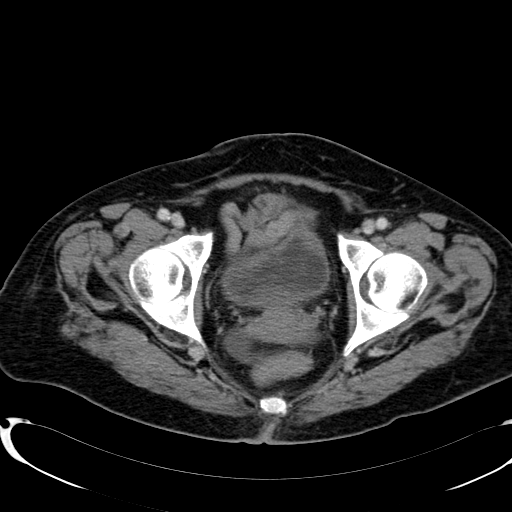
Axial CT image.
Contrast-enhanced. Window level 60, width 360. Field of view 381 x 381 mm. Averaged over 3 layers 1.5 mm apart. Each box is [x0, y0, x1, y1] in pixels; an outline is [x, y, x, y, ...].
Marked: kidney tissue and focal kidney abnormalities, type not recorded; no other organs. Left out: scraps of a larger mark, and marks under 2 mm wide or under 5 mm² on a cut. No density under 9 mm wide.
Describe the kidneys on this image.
No kidney is on this slice, which lies about 15 cm below the level of the kidneys.